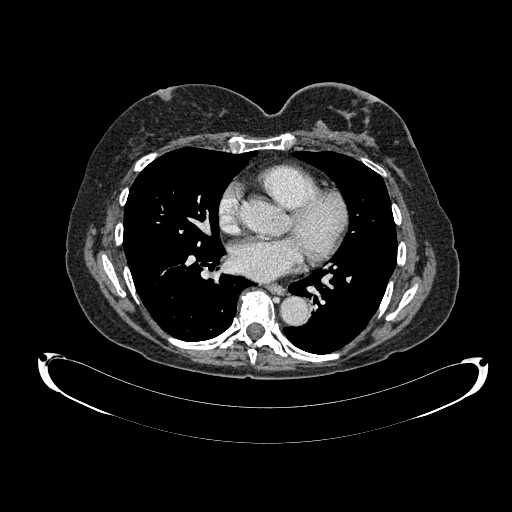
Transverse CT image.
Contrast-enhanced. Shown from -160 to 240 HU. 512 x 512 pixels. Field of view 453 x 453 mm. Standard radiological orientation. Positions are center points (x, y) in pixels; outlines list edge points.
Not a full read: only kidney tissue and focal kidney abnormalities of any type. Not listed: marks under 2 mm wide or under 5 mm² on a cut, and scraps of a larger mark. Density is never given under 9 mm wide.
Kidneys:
The slice lies above the level of the kidneys, by about 12 cm; no kidney tissue is cut.